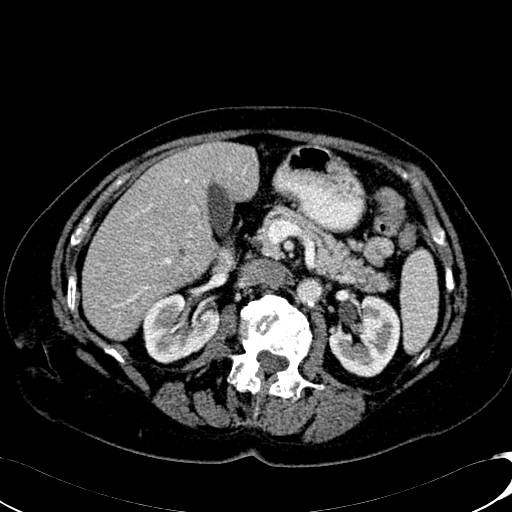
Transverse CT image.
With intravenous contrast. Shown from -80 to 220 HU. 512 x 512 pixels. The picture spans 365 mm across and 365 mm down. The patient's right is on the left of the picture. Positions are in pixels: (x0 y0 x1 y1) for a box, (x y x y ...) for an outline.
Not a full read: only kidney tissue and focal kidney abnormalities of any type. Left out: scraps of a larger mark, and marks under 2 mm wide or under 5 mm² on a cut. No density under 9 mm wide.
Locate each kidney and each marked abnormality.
Right kidney tissue: outline (174 295 182 296 185 300 185 307 179 317 181 320 187 320 188 324 190 325 192 321 194 321 206 309 215 309 217 310 220 316 219 327 217 328 215 335 198 351 192 353 191 355 183 356 178 361 161 363 156 361 152 356 150 356 149 352 147 351 146 342 144 341 144 320 146 319 147 313 149 312 151 306 154 303 158 302 160 299 163 299 164 297). Left kidney tissue: outline (366 297 377 297 378 299 382 299 384 302 389 304 392 309 396 311 398 319 400 320 400 337 398 338 396 352 394 353 391 361 387 364 386 368 379 375 372 377 355 375 354 373 346 370 338 361 337 357 331 352 330 345 328 344 328 338 330 337 332 332 337 330 344 331 349 340 353 344 361 343 360 327 363 315 361 304), at the level of its interpolar region.
No focal abnormality is marked in either kidney on this image.